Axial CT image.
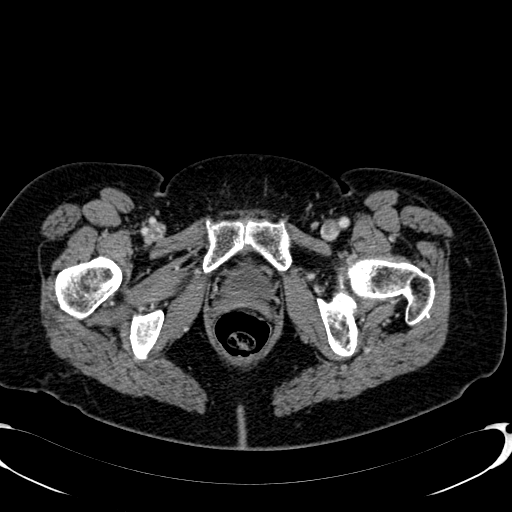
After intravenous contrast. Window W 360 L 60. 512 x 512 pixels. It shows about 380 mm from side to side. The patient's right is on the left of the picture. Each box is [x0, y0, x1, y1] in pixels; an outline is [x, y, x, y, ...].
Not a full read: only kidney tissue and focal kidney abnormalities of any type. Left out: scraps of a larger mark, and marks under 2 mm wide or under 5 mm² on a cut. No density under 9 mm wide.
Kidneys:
No kidney is on this slice, which lies roughly 18 cm below the level of the kidneys.